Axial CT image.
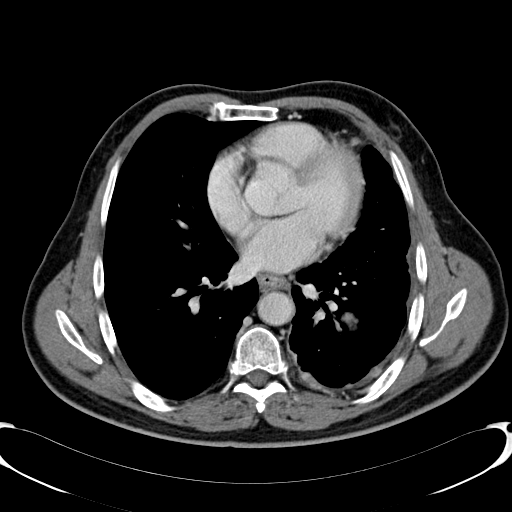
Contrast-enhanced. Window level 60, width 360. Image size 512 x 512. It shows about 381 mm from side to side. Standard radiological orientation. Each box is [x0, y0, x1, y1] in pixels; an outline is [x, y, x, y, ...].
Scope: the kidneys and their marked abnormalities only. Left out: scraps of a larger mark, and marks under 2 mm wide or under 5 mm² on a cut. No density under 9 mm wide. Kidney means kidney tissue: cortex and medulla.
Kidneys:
No kidney is on this slice, which lies roughly 13 cm above the level of the kidneys.